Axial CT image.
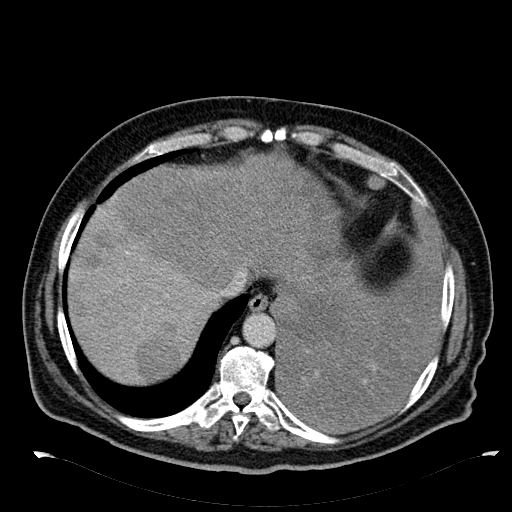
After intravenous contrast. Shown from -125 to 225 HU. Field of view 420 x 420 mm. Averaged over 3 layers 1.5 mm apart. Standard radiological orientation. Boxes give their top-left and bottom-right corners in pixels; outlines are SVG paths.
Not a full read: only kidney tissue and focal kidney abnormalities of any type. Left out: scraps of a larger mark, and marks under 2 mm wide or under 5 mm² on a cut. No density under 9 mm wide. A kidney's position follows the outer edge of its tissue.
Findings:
No kidney is on this slice, which lies roughly 8 cm above the level of the kidneys.